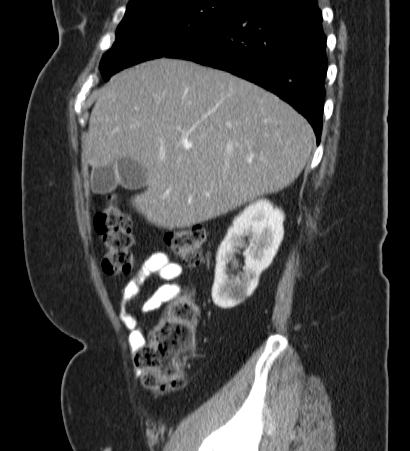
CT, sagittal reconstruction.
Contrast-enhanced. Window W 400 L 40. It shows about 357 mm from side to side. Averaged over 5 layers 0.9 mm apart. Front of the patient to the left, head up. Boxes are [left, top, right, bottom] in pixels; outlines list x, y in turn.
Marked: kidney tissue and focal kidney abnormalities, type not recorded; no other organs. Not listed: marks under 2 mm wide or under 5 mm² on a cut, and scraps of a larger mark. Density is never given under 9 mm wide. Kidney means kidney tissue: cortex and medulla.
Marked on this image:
Right kidney tissue: outline [258, 200, 269, 201, 275, 208, 278, 208, 283, 212, 284, 219, 282, 240, 270, 266, 259, 276, 257, 286, 249, 296, 246, 296, 248, 285, 243, 280, 229, 280, 234, 281, 236, 285, 232, 288, 231, 296, 238, 303, 232, 308, 221, 308, 216, 305, 212, 297, 212, 289, 216, 273, 217, 253, 219, 246, 225, 238, 228, 229, 233, 224, 234, 219, 250, 204].
23 x 18 mm focal lesion of the right kidney, lower pole, at [228, 278, 249, 303]; mean about 40 HU, lower than the kidney tissue beside it (about 105 HU).
Focal lesion of the right kidney, posterior lower pole, 8 x 5 mm, at [249, 272, 257, 282].